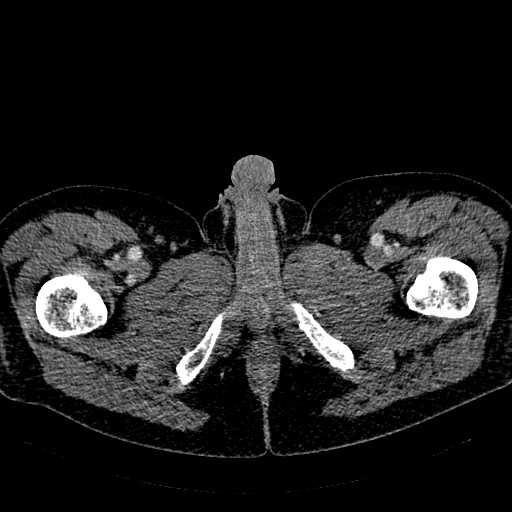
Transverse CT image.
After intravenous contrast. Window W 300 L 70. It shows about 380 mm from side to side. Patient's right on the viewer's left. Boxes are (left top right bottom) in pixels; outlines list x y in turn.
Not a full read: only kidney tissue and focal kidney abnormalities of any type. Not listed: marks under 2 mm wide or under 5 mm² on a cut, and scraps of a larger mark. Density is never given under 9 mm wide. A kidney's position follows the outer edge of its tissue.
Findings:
This slice is about 23 cm below the level of the kidneys and shows no kidney.